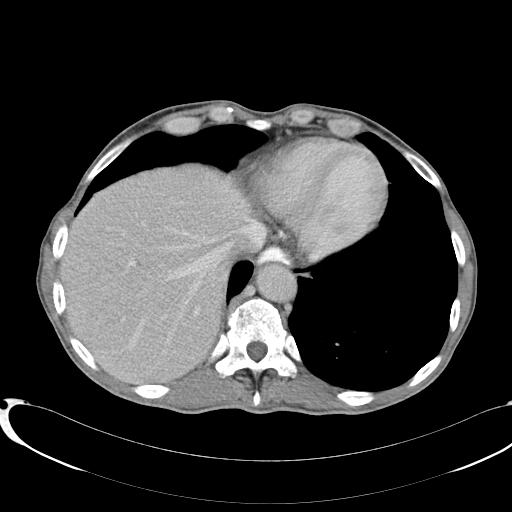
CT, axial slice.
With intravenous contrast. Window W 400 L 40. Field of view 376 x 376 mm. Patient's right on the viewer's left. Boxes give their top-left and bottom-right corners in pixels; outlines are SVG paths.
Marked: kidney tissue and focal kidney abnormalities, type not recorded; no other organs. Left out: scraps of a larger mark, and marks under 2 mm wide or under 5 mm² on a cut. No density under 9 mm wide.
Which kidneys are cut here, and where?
This slice is roughly 3 cm above the level of the kidneys and shows no kidney.
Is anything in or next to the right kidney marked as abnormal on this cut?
No.
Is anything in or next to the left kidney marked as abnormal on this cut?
No.